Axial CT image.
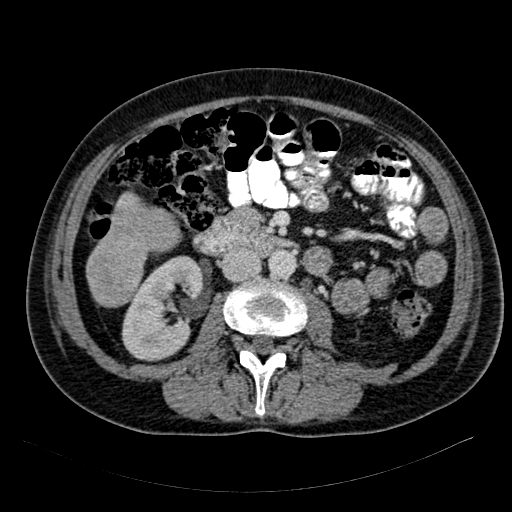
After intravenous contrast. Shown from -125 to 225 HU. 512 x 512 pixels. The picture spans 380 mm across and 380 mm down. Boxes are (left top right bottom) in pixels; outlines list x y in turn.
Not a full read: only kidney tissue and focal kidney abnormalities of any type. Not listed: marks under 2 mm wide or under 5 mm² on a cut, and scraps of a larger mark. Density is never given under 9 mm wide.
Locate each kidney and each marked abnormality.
Right kidney tissue: (120 255 204 362), at the level of its interpolar region. The left kidney ends at about this level.
The right kidney shows no marked abnormality here.